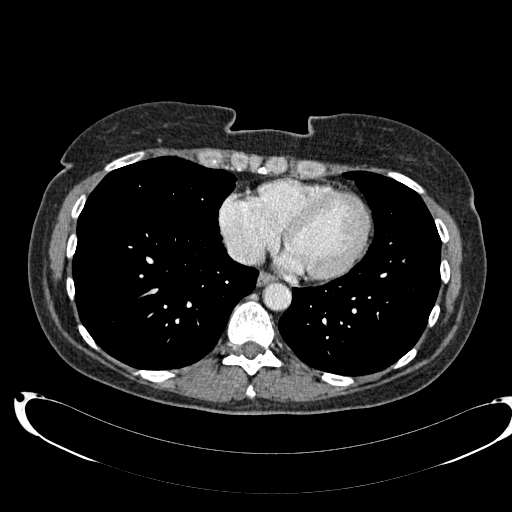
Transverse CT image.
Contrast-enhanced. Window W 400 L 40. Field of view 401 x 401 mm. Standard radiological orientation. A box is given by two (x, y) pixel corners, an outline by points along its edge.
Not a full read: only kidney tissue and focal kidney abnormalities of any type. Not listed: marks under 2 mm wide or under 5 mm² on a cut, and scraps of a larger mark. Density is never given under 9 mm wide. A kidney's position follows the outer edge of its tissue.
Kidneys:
The slice lies above the level of the kidneys, by roughly 8 cm; no kidney tissue is cut.